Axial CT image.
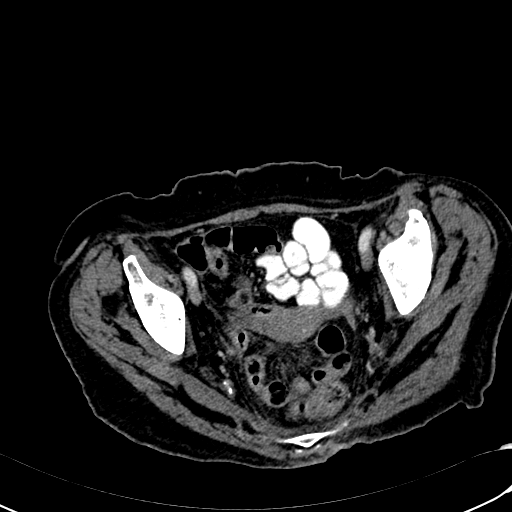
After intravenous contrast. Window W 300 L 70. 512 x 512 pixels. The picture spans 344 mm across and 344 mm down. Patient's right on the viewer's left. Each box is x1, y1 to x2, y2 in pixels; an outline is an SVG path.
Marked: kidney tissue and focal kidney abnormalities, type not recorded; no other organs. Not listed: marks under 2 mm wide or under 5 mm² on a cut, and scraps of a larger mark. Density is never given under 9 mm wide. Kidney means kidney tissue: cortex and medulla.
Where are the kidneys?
The slice lies below the level of the kidneys, by roughly 13 cm; no kidney tissue is cut.
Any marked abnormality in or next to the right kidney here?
No.
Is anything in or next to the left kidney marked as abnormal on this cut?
No.